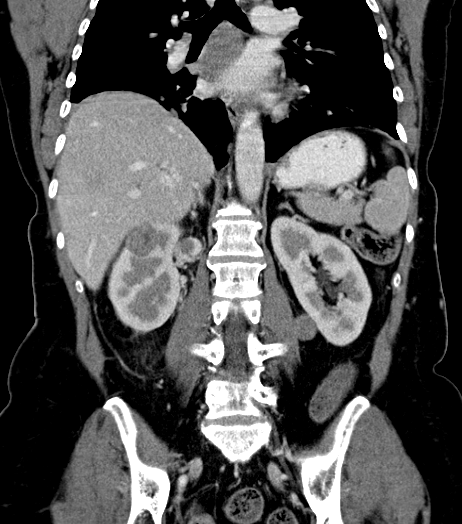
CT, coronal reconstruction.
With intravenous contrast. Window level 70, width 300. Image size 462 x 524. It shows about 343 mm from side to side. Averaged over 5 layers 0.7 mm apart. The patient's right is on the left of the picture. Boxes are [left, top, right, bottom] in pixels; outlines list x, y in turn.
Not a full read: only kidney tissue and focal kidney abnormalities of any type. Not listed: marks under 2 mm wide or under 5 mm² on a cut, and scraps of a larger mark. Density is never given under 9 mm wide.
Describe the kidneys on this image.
Right kidney tissue: outline [154, 221, 163, 221, 176, 226, 179, 229, 181, 236, 192, 243, 192, 251, 189, 253, 184, 253, 181, 256, 182, 286, 180, 298, 177, 303, 176, 309, 170, 318, 157, 330, 148, 334, 137, 334, 119, 318, 110, 298, 109, 281, 112, 270, 119, 260, 119, 254, 124, 248, 128, 248, 132, 253, 139, 257, 142, 257, 162, 245, 166, 236, 156, 231, 152, 227, 146, 225]. Left kidney tissue: [269, 214, 374, 348].
- The right kidney has a focal abnormality of 30 by 21 mm, lateral part, at [125, 225, 167, 258]; attenuation near 60 HU, hypodense to the adjacent parenchyma (115 HU).
No focal abnormality is recorded in the left kidney on this cut.